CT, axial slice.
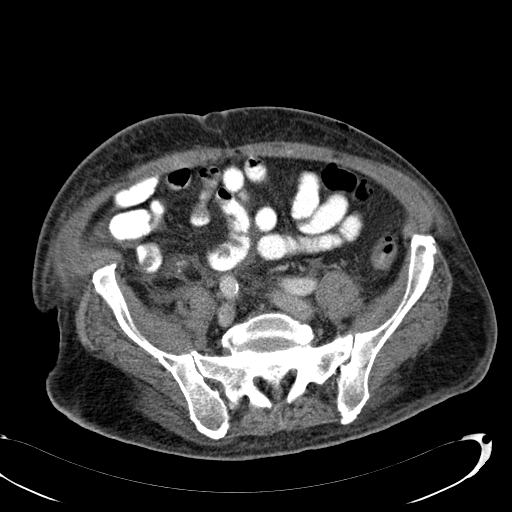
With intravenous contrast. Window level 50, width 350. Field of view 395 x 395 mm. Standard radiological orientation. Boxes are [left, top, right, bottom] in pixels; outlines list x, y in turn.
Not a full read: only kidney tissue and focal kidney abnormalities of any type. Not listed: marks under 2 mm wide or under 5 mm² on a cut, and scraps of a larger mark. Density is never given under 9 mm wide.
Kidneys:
The slice lies below the level of the kidneys, by about 3 cm; no kidney tissue is cut.